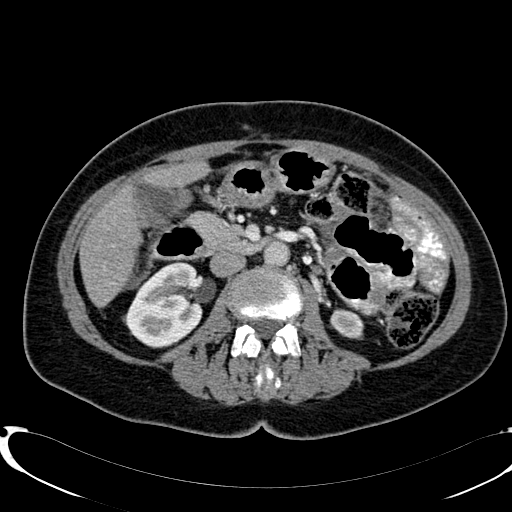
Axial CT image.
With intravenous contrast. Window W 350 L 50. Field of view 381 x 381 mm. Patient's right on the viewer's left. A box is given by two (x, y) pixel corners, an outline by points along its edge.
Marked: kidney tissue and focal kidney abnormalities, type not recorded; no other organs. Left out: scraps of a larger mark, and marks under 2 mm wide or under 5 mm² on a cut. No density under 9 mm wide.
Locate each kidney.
Right kidney tissue: outline (173, 263) (187, 263) (188, 265) (194, 267) (196, 271) (195, 280) (187, 286) (182, 286) (177, 290) (176, 293) (183, 296) (185, 300) (190, 304) (198, 304) (202, 308) (202, 317) (200, 318) (198, 325) (183, 339) (177, 341) (172, 345) (164, 345) (163, 347) (152, 347) (151, 345) (146, 345) (142, 343) (133, 335) (128, 325) (126, 324) (126, 314) (128, 313) (130, 305) (133, 303) (138, 290) (146, 282) (150, 280) (153, 275) (158, 273) (164, 267) (172, 265), at the level of its interpolar region. Left kidney tissue: outline (339, 309) (349, 310) (350, 312) (355, 313) (363, 321) (363, 335) (359, 339) (351, 339) (350, 337) (343, 336) (332, 327) (331, 325) (332, 314) (333, 312) (335, 312) (336, 310); the slice crosses its lower pole.
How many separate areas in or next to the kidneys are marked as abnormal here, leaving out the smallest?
None.
No focal abnormality is marked in either kidney on this image.